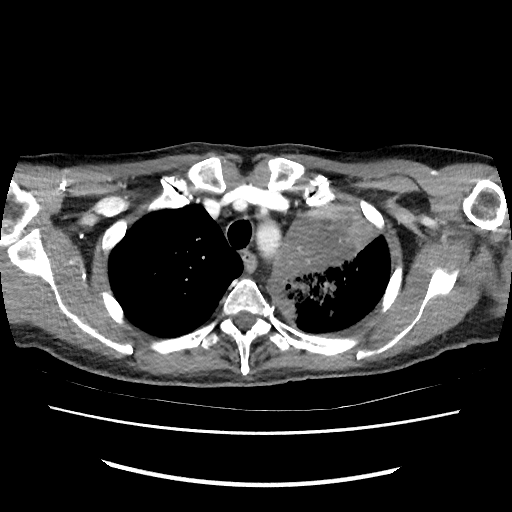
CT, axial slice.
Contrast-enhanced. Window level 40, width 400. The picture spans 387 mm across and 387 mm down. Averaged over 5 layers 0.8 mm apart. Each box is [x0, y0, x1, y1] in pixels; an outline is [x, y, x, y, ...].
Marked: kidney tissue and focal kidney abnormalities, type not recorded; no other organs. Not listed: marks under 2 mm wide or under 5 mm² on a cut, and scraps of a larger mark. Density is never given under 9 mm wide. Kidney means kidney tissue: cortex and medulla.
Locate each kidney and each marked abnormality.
No kidney is on this slice, which lies about 23 cm above the level of the kidney.